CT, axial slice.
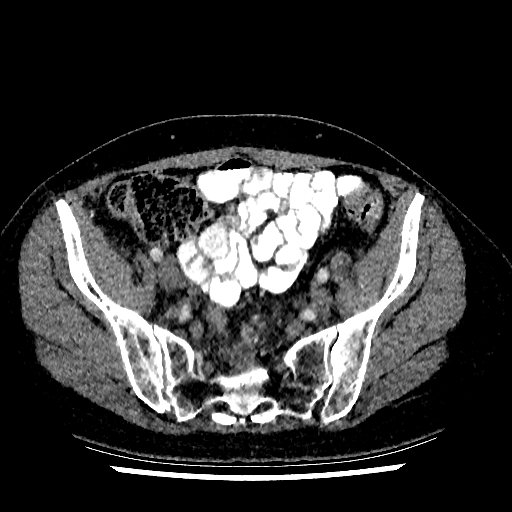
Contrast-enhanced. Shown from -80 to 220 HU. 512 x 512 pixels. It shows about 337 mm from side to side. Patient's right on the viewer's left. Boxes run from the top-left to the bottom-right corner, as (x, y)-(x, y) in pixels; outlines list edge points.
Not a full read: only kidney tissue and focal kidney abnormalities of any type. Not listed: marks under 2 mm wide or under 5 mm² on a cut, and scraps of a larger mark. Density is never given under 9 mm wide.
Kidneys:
This slice is about 10 cm below the level of the kidneys and shows no kidney.